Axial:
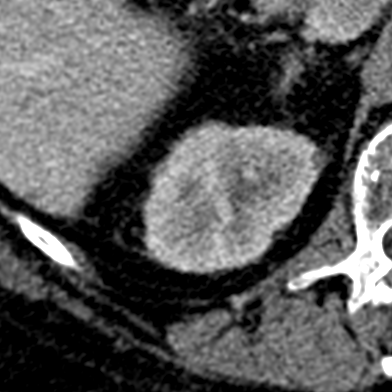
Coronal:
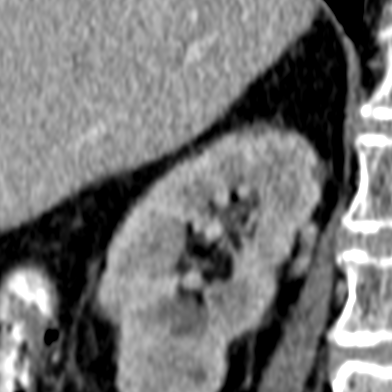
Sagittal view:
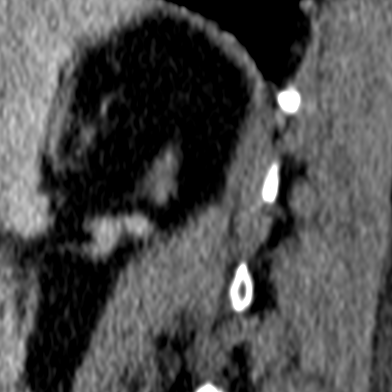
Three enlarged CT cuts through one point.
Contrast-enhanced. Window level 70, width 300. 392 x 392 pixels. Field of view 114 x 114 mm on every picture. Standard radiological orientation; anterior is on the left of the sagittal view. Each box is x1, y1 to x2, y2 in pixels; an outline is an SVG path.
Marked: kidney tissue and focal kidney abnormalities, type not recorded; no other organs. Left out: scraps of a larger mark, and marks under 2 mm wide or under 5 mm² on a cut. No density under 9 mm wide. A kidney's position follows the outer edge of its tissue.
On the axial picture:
The right renal parenchyma is at x1=144 y1=119 x2=325 y2=276; the slice crosses its upper pole.
[{"finding": "lesion", "kidney": "right", "site": "posteromedial part", "size": "6 mm", "location": "x1=270 y1=223 x2=290 y2=243"},
{"finding": "lesion", "kidney": "right", "site": "medial part", "size": "7 mm", "location": "x1=309 y1=146 x2=335 y2=171"}]
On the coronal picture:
Right kidney tissue: x1=99 y1=124 x2=326 y2=391 (partly outside the picture).
[{"finding": "lesion", "kidney": "right", "notes": "seen only at its margin on this cut", "location": "x1=119 y1=257 x2=140 y2=271"},
{"finding": "lesion", "kidney": "right", "notes": "under 5 mm on this cut", "location": "x1=191 y1=365 x2=210 y2=384"},
{"finding": "lesion", "kidney": "right", "site": "medial upper pole", "size": "7 mm", "location": "x1=309 y1=158 x2=334 y2=183"}]
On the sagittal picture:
On the right, this cut meets only the lesion; it joins the kidney tissue on other slices.
[{"finding": "lesion", "kidney": "right", "size": "10 mm", "location": "x1=146 y1=149 x2=171 y2=183"}]
The lesion at x1=309 y1=146 x2=335 y2=171 (axial), x1=309 y1=158 x2=334 y2=183 (coronal) and x1=146 y1=149 x2=171 y2=183 (sagittal) is one and the same: right kidney, medial upper pole, transverse 6 mm, AP 6 mm, craniocaudal 9 mm.